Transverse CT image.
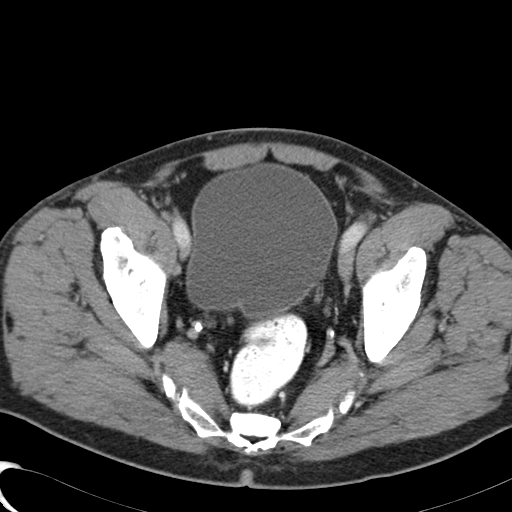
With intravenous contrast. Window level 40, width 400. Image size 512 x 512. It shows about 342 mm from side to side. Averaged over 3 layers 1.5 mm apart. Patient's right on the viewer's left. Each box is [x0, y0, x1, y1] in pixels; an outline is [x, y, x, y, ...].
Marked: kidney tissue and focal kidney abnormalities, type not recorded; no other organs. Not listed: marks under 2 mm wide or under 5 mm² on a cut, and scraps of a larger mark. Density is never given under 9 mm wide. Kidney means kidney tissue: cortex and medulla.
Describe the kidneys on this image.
No kidney is on this slice, which lies about 11 cm below the level of the kidneys.